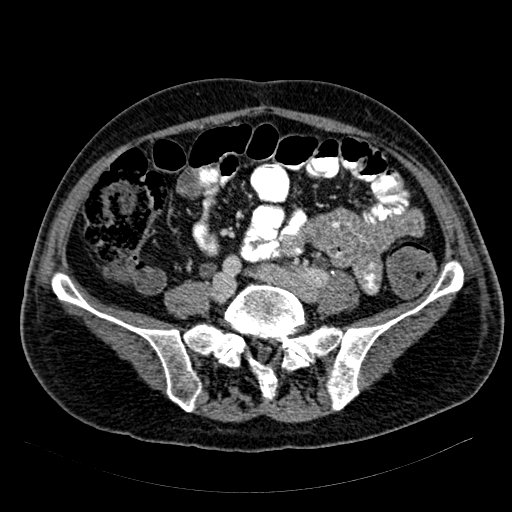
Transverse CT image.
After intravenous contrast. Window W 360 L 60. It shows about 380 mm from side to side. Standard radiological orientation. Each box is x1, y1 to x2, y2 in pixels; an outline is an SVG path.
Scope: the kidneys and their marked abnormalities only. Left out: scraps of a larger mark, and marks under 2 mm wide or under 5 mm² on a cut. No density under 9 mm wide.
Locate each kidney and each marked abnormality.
This slice is about 3 cm below the level of the kidneys and shows no kidney.